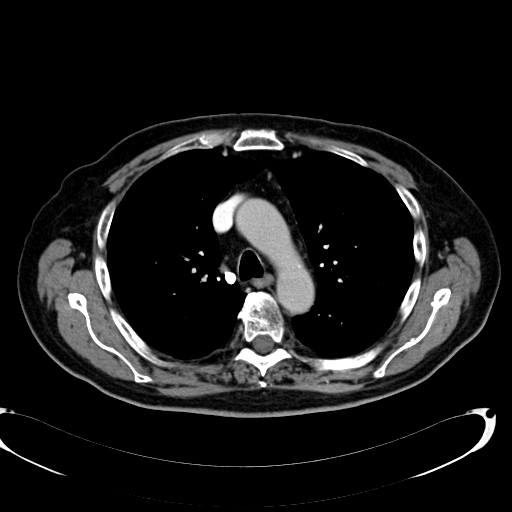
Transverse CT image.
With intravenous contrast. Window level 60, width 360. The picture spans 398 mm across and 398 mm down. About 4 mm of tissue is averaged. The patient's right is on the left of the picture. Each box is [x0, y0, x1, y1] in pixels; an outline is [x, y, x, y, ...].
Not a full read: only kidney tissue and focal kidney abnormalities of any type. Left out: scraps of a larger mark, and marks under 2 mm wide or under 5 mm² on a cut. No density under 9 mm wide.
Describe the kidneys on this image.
No kidney is on this slice, which lies about 18 cm above the level of the kidneys.